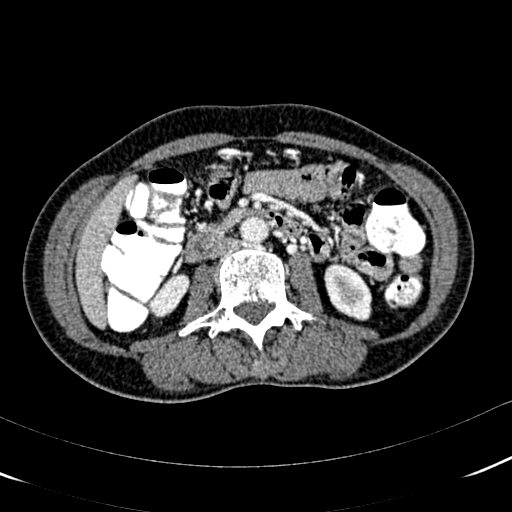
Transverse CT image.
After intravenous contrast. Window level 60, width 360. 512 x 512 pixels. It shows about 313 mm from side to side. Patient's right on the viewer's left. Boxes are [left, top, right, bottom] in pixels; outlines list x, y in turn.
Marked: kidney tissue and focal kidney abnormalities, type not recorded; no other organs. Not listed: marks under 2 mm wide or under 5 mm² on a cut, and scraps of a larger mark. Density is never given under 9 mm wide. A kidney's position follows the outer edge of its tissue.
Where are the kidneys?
Right kidney tissue: [147, 271, 192, 319]; the slice crosses its lower pole. Left kidney tissue: [324, 263, 373, 321], cut through its lower pole.
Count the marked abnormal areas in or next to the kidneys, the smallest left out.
None.
No focal lesion is recorded in either kidney on this cut.